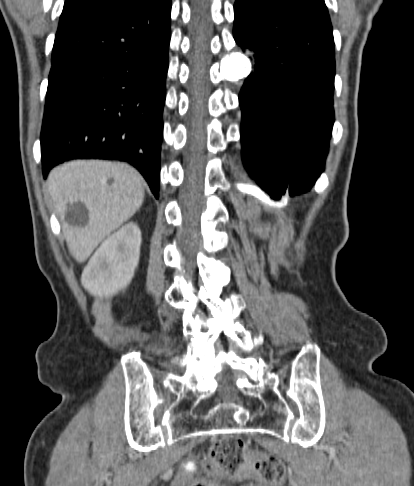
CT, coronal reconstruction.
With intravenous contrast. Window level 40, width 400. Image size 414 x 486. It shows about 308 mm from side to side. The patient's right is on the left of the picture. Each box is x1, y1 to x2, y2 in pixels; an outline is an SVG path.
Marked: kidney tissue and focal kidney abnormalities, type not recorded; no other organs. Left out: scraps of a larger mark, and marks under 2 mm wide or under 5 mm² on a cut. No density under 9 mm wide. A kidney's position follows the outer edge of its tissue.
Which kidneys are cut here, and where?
Right kidney tissue: x1=79 y1=220 x2=144 y2=302. The left kidney is not seen on this cut.
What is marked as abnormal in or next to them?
No abnormality is recorded in the right kidney on this cut.